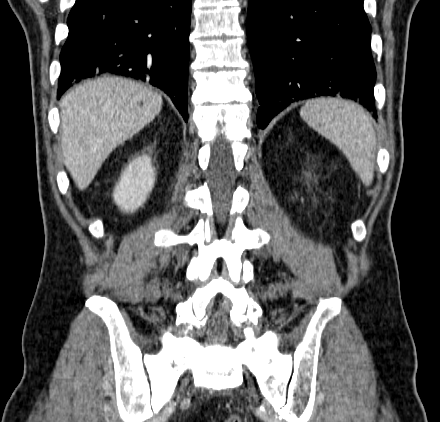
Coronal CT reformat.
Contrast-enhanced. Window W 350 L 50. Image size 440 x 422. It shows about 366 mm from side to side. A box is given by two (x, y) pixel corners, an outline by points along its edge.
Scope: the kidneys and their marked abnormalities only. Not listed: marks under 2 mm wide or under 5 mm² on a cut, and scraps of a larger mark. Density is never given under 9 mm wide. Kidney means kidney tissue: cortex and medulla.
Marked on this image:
Right kidney (111, 155)-(159, 215). The left kidney is not seen on this cut.
No lesion is recorded in the right kidney on this cut.